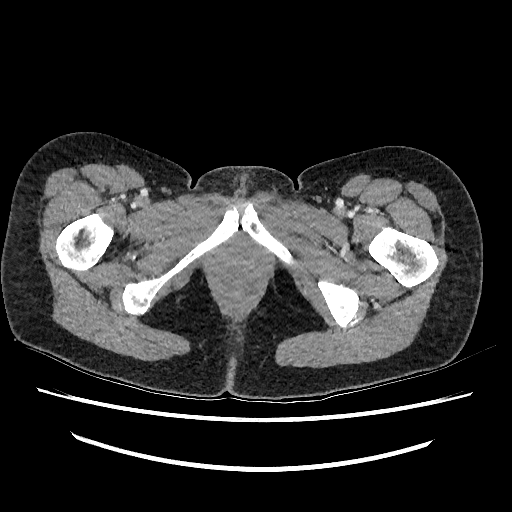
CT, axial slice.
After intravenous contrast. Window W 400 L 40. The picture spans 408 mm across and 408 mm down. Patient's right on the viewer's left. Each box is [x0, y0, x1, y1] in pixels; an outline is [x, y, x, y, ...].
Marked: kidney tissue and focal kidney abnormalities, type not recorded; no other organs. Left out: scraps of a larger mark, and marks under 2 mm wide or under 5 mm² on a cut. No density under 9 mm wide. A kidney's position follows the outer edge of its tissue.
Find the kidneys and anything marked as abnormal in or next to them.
This slice is roughly 24 cm below the level of the kidneys and shows no kidney.